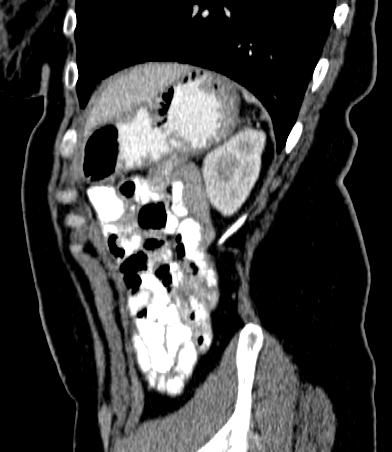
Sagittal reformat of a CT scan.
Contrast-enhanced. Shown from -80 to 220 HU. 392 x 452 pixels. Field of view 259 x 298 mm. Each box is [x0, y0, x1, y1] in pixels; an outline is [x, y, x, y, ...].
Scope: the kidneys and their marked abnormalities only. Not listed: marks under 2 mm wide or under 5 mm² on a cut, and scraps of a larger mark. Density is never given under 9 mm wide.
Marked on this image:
Left kidney tissue: [201, 125, 268, 218].
The left kidney shows no marked focal lesion here.